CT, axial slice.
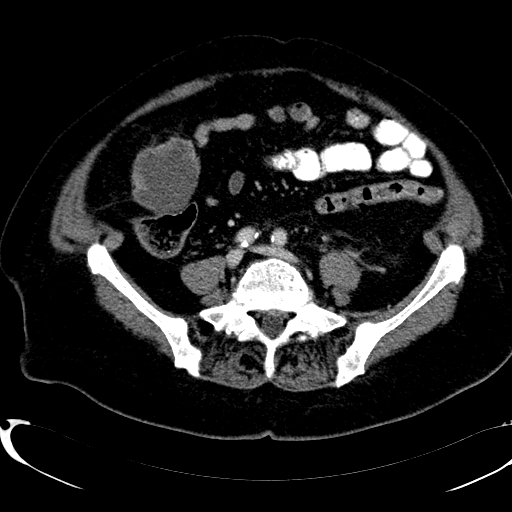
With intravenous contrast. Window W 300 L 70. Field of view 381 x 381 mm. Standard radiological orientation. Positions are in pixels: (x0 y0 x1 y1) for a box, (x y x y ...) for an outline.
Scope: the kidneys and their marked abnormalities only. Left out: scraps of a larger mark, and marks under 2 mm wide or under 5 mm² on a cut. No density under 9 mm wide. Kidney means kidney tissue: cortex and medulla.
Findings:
No kidney is on this slice, which lies roughly 3 cm below the level of the kidneys.